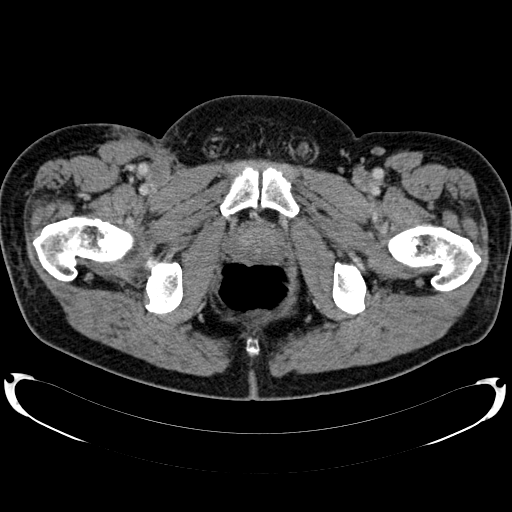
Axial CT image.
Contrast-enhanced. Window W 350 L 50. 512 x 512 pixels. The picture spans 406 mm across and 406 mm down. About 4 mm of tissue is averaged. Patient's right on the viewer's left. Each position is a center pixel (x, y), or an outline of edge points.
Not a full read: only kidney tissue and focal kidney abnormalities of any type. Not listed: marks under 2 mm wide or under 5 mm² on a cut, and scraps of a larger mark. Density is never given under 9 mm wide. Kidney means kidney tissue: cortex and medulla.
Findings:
This slice is about 21 cm below the level of the kidneys and shows no kidney.